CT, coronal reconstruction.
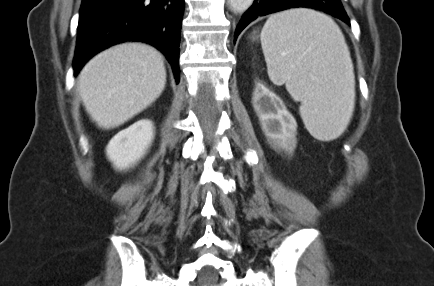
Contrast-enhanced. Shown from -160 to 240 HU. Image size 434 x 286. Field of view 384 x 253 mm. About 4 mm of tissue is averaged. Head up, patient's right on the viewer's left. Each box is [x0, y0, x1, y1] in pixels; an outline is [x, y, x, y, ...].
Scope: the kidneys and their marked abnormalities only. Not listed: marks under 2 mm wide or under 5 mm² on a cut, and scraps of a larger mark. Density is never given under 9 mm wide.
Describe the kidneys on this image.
Right kidney [104, 117, 156, 172]. The left renal parenchyma is at [250, 81, 299, 155].
No focal abnormality is marked in either kidney on this image.